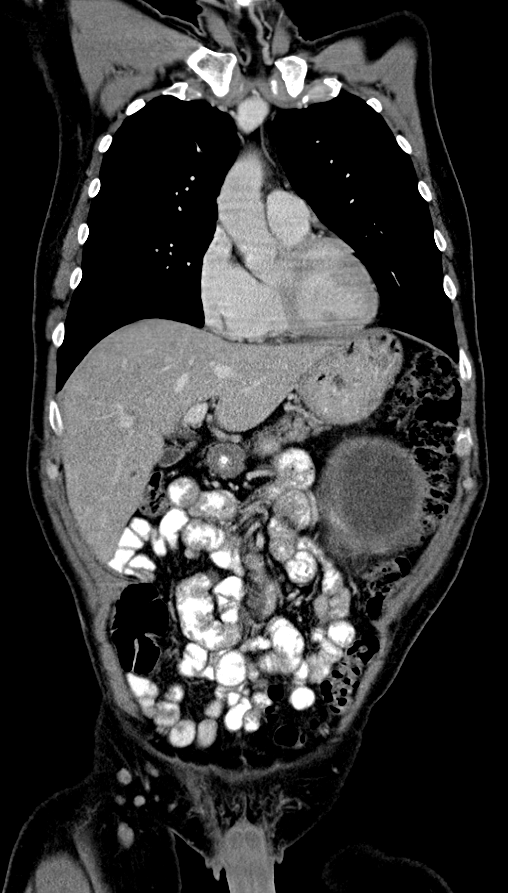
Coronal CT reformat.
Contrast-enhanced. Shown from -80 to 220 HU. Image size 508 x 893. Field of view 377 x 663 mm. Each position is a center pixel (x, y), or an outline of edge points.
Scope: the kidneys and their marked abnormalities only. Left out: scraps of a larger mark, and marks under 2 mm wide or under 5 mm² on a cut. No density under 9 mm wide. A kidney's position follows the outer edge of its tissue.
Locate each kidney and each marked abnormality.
No right kidney on this image. Left kidney tissue: outline (322, 487) (326, 489) (328, 498) (334, 504) (343, 510) (343, 522) (350, 534) (366, 547) (370, 557) (359, 554) (352, 546) (340, 539) (334, 533) (331, 525) (319, 505) (320, 492).
The left kidney has a lesion of 9.0 x 7.1 cm, outline (356, 440) (382, 440) (398, 445) (410, 455) (415, 462) (421, 472) (425, 486) (425, 492) (422, 498) (420, 525) (418, 529) (407, 544) (396, 553) (386, 557) (370, 554) (360, 542) (354, 539) (349, 534) (342, 522) (343, 511) (328, 499) (325, 489) (325, 469) (329, 456) (345, 443); attenuation near 25 HU, darker than the nearby kidney tissue (about 55 HU).